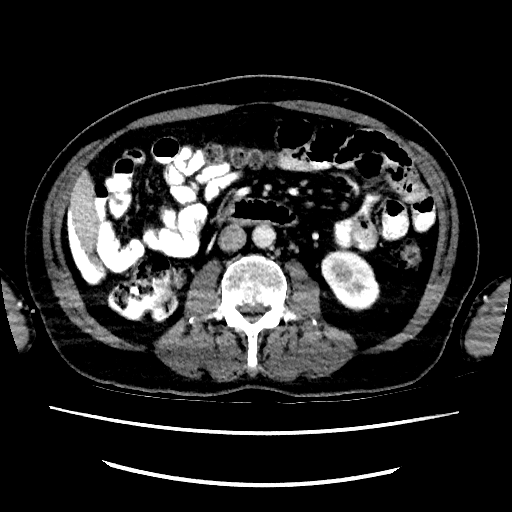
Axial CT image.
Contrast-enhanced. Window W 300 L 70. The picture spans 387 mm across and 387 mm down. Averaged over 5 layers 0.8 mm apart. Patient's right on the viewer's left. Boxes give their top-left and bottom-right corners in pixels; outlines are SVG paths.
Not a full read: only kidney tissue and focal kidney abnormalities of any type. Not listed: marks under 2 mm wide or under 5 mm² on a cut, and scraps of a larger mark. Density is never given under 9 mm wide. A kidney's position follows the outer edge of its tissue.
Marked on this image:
No right kidney on this image. The left renal parenchyma is at x1=319 y1=249 x2=380 y2=310, at the level of its lower pole.
No focal abnormality is marked in the left kidney on this image.